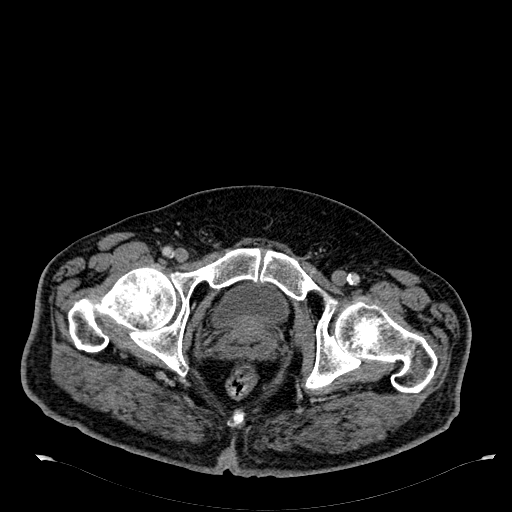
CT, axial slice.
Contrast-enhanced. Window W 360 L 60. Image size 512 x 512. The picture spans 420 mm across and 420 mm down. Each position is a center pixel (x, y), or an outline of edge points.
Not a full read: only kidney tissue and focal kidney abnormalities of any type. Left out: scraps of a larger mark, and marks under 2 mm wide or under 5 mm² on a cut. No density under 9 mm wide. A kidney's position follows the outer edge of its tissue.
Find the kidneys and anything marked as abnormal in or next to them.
The slice lies below the level of the kidneys, by about 20 cm; no kidney tissue is cut.